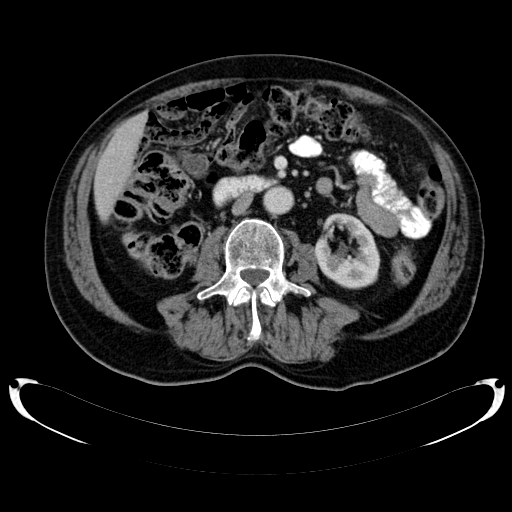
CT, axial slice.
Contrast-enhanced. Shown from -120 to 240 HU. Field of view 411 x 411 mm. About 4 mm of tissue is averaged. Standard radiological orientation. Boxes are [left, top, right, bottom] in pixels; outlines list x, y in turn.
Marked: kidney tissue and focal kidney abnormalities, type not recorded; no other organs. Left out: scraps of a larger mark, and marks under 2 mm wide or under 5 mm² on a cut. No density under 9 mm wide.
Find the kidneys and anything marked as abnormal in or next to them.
This cut lies at the very end of the right kidney. The left renal parenchyma is at [313, 212, 382, 290].
No lesion is recorded in the left kidney on this cut.